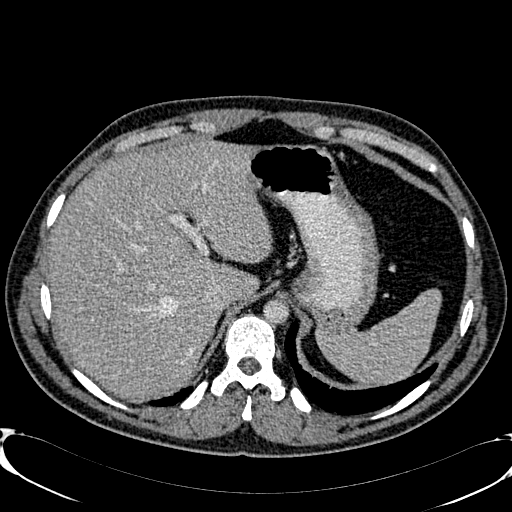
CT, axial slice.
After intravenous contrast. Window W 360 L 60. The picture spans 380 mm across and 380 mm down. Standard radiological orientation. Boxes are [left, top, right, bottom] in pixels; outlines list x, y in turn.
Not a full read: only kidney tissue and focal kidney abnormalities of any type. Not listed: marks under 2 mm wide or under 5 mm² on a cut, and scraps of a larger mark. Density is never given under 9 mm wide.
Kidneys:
This slice is less than 3 cm above the level of the kidneys and shows no kidney.